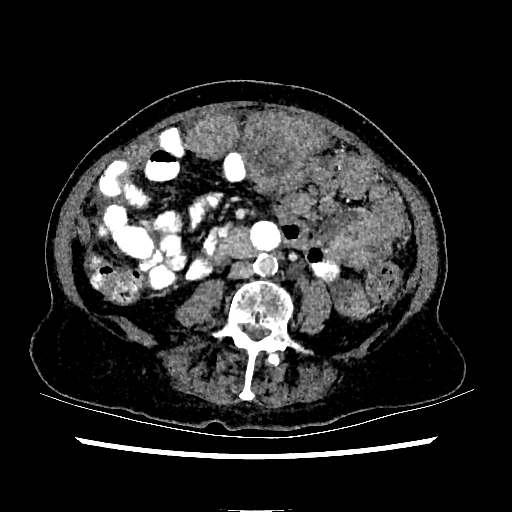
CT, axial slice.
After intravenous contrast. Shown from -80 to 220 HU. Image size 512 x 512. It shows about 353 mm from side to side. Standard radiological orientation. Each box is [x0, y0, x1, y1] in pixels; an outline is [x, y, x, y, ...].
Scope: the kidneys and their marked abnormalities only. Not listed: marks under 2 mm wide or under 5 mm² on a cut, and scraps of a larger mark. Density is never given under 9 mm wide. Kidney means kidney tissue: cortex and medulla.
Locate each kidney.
The slice lies below the level of the kidneys, by less than 3 cm; no kidney tissue is cut.
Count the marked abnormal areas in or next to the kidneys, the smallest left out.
None.